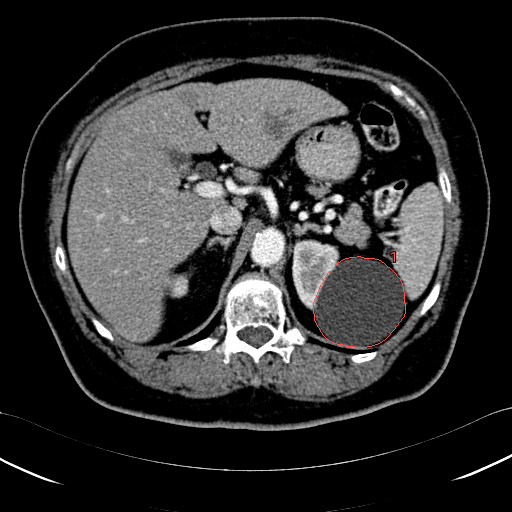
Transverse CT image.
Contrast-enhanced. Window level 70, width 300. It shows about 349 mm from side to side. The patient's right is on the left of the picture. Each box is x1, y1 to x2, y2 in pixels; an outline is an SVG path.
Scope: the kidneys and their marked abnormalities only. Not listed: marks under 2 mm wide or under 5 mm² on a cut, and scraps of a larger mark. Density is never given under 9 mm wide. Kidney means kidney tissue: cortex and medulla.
Right kidney tissue: outline M195 268L194 276L189 280L188 292L185 295L182 296H173L170 293L169 290L170 280L173 277L178 276L179 274H187L188 273L191 274L192 270Z, at the level of its upper third. Left kidney tissue: outline M301 241H313L331 246L335 248L338 253L336 260L338 266L329 274L325 280L316 300L314 312L300 297L294 286L293 281L292 263L294 248Z.
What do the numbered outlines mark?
1. The left kidney has a focal lesion of 63 x 60 mm, mean about 5 HU, close to water in density, lower than the kidney tissue beside it (about 125 HU).